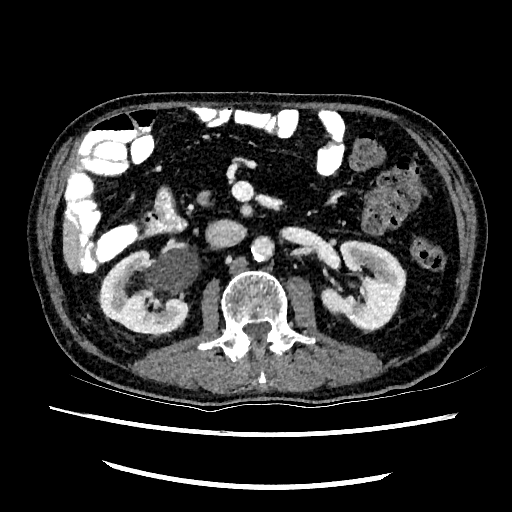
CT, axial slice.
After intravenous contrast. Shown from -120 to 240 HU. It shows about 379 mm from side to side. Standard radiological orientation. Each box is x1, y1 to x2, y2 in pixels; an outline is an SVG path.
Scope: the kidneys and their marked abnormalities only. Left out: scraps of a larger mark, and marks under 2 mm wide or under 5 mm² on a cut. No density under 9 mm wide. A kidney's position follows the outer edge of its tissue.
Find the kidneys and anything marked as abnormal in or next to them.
Right kidney tissue: outline M136 251H146L147 253H149V260L151 263L149 264V266L137 270L128 279L126 286L127 295L129 297L135 295L142 296L145 299V307L150 312L162 311L165 308L166 304L172 300H180L183 303H185L188 307V315L186 316L181 326L175 328L172 331L166 332L165 334H143L142 332L131 331L129 328L123 326L117 320H112L110 317L105 315L103 309L101 308L100 293L104 278L108 275V273L111 271L113 267L117 265L122 259L132 253H135Z; the slice crosses its middle third. Left kidney tissue: outline M349 240L372 243L373 245L381 247L382 249L388 251L397 259V261L403 267L404 272L406 273L405 286L403 292L401 293L399 305L397 306L396 311L390 318L389 322L381 328H378L377 330H362L361 328L351 323L349 318L343 315L342 313L332 312L324 304L323 301V290L326 288L334 289L341 297L351 296L359 303L362 304L366 300V291L363 288V281L367 278H372L374 276V273L372 269L366 266H358L357 269H350L346 265L342 257V254L340 253V245Z, cut through its middle third.
No abnormality is recorded in the left kidney on this cut.